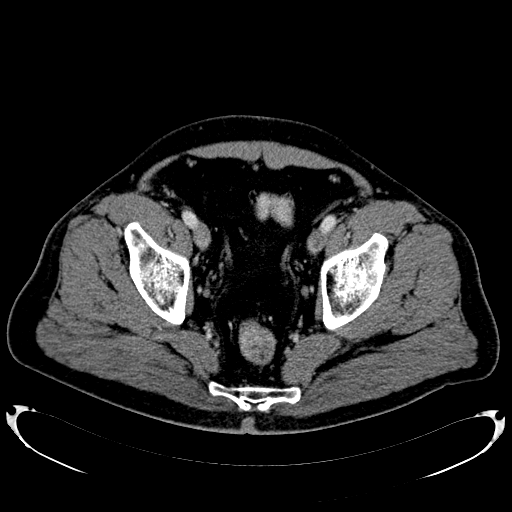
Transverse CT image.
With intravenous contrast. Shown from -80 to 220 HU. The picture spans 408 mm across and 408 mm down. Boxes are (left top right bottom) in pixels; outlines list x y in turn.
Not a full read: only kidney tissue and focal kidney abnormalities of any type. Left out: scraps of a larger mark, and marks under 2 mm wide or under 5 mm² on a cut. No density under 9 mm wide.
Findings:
The slice lies below the level of the kidneys, by roughly 11 cm; no kidney tissue is cut.